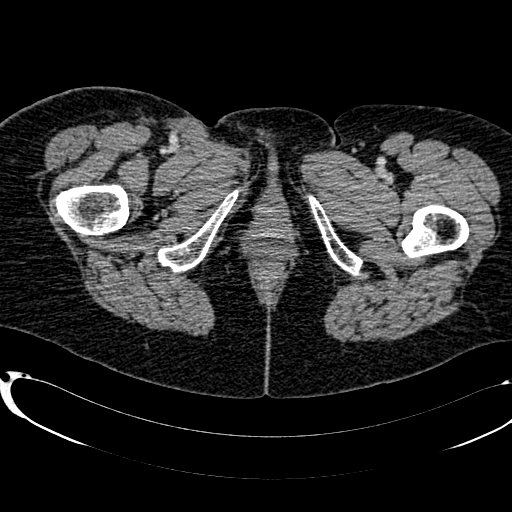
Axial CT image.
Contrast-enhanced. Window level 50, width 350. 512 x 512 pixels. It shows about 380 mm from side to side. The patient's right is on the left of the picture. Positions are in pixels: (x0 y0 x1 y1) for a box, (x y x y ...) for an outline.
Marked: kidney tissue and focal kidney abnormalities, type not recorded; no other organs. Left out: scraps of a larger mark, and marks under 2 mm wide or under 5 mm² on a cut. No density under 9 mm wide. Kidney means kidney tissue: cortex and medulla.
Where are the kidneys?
This slice is roughly 19 cm below the level of the kidneys and shows no kidney.
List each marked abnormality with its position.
None.